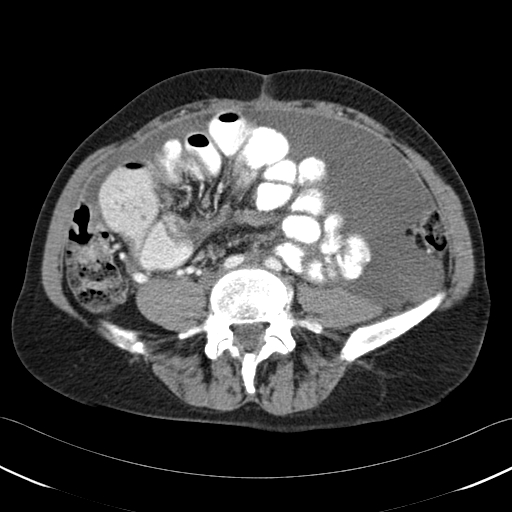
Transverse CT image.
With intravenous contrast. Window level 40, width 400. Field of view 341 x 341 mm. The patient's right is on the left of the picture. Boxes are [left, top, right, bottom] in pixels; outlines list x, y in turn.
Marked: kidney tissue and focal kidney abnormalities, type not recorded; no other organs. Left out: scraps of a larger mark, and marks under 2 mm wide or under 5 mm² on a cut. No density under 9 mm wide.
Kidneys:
The slice lies below the level of the kidneys, by roughly 5 cm; no kidney tissue is cut.